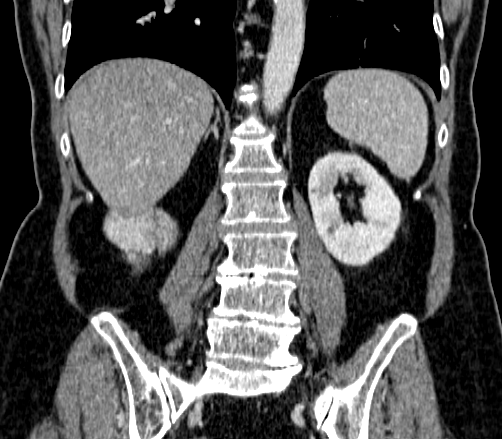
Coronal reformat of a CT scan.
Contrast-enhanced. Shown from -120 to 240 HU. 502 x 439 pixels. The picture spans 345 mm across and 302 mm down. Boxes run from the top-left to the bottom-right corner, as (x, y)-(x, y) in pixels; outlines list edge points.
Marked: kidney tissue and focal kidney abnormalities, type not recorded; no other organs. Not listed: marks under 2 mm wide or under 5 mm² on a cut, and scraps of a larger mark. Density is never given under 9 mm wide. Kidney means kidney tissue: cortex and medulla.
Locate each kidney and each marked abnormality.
The right kidney is absent. Left kidney tissue: outline (330, 153) (346, 153) (348, 155) (357, 155) (358, 157) (362, 157) (365, 159) (374, 166) (384, 180) (391, 186) (399, 199) (402, 216) (397, 231) (390, 244) (384, 251) (377, 255) (368, 264) (364, 264) (362, 266) (355, 266) (353, 264) (345, 264) (341, 262) (332, 253) (328, 245) (318, 235) (313, 220) (310, 200) (308, 196) (308, 181) (310, 172) (313, 166) (320, 159).
- Lesion of the left kidney, at (311, 187)-(318, 193); under 5 mm on this cut.
- Lesion of the left kidney, medial part, 5 mm, at (326, 226)-(336, 234).